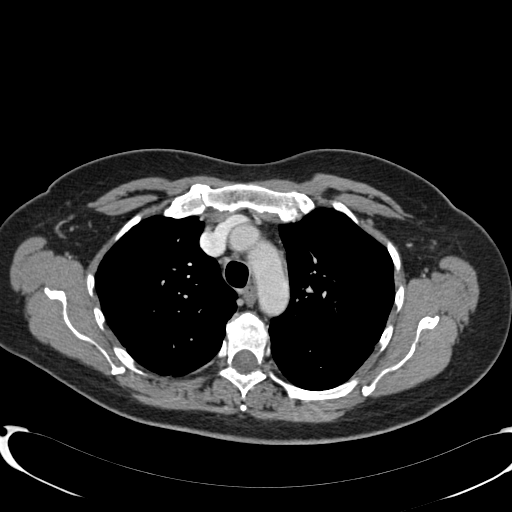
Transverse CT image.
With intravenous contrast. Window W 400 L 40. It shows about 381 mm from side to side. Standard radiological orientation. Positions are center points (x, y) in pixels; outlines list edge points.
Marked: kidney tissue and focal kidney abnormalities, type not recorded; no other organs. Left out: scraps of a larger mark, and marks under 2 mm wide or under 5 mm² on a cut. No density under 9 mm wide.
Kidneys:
No kidney is on this slice, which lies roughly 19 cm above the level of the kidneys.